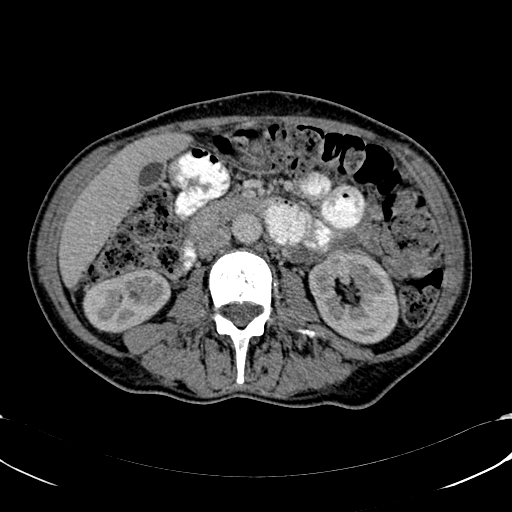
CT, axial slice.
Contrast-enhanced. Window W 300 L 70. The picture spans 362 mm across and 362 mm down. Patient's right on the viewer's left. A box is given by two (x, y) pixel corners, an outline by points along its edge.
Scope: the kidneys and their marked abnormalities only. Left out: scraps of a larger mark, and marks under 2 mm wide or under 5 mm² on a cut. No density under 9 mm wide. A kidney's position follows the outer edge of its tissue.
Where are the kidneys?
Right kidney tissue: outline (137, 270) (149, 270) (161, 275) (170, 285) (170, 298) (157, 314) (143, 324) (130, 330) (121, 333) (110, 333) (96, 328) (90, 322) (85, 313) (84, 305) (87, 293) (95, 285) (103, 281) (110, 280) (112, 278) (120, 278) (122, 276) (130, 274) (130, 272) (134, 272), at the level of its lower pole. Left kidney tissue: outline (336, 250) (345, 250) (342, 252) (343, 253) (363, 254) (371, 259) (378, 261) (388, 274) (393, 284) (398, 309) (397, 324) (391, 334) (378, 343) (369, 345) (352, 342) (331, 330) (324, 323) (320, 316) (317, 303) (313, 298) (311, 289) (309, 287) (309, 270) (315, 265) (322, 262) (330, 253).
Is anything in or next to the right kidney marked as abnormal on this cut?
No. No focal abnormality is marked in the right kidney on this image.
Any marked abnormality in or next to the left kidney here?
None to list on this cut.